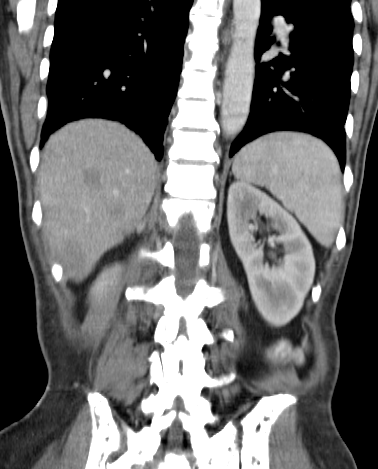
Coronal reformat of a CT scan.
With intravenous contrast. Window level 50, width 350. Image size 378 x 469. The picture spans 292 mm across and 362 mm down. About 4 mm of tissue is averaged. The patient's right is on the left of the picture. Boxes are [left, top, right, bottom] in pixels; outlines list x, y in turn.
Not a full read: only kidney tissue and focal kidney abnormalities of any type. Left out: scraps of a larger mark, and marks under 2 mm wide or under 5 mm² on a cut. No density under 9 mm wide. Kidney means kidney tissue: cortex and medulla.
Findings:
The right renal parenchyma is at [91, 266, 120, 295]. Left kidney [226, 179, 317, 327].
No focal abnormality is marked in either kidney on this image.